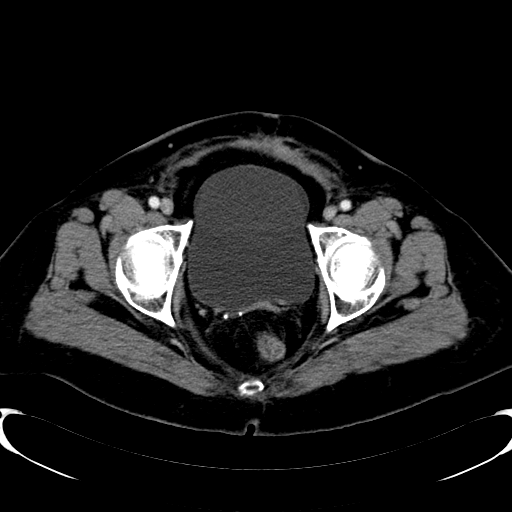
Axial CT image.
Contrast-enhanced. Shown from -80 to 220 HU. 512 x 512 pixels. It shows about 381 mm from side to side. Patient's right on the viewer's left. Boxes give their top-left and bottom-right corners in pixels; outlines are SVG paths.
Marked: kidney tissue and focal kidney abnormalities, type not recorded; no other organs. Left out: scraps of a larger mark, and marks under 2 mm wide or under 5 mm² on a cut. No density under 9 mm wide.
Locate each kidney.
The slice lies below the level of the kidneys, by roughly 15 cm; no kidney tissue is cut.
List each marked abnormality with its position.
None.